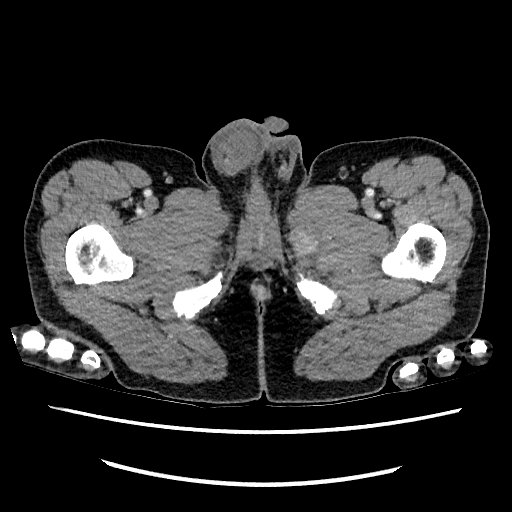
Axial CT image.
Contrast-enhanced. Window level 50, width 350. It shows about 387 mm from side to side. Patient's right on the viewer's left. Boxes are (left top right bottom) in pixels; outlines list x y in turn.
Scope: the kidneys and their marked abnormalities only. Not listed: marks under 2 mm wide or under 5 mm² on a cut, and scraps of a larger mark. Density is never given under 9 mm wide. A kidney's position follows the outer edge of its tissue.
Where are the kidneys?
The slice lies below the level of the kidney, by about 25 cm; no kidney tissue is cut.
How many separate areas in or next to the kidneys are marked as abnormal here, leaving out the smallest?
None.